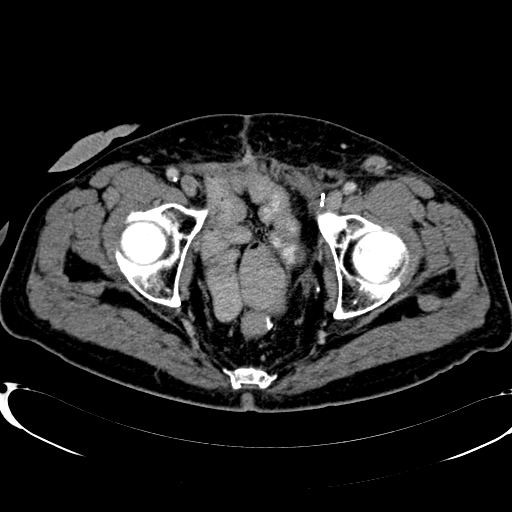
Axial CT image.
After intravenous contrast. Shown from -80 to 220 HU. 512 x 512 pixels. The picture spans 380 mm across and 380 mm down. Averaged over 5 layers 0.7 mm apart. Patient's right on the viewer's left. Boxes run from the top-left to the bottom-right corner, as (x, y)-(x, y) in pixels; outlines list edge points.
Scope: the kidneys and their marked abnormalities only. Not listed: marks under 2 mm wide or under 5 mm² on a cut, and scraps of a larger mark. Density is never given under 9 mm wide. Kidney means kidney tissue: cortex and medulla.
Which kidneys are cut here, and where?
The slice lies below the level of the kidney, by about 13 cm; no kidney tissue is cut.
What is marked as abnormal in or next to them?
None.